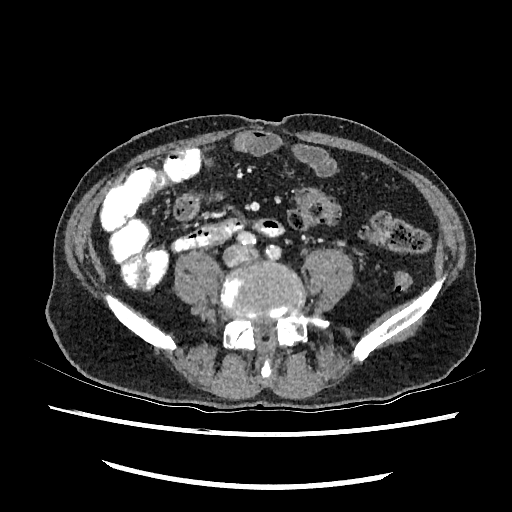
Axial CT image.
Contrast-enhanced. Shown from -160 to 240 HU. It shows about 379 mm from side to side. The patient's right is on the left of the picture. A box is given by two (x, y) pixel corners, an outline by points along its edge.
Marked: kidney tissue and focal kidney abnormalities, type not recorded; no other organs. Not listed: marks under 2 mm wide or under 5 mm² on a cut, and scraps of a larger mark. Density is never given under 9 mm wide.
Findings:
No kidney is on this slice, which lies roughly 4 cm below the level of the kidneys.